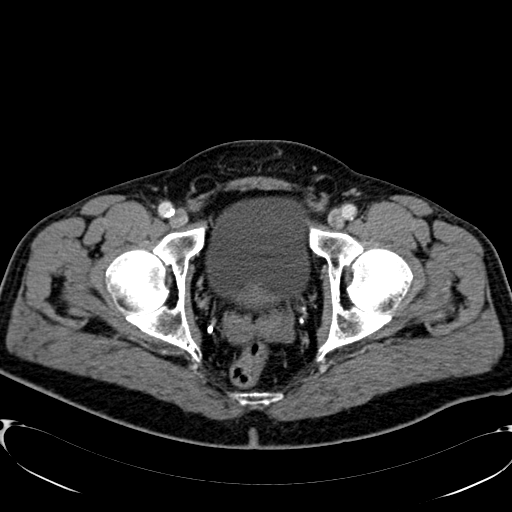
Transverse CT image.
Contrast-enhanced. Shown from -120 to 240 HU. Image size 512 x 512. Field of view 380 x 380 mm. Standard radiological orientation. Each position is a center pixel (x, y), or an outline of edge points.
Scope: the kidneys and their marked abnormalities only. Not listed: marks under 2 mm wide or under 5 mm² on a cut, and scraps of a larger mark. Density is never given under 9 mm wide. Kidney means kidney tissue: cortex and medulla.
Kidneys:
The slice lies below the level of the kidney, by about 18 cm; no kidney tissue is cut.